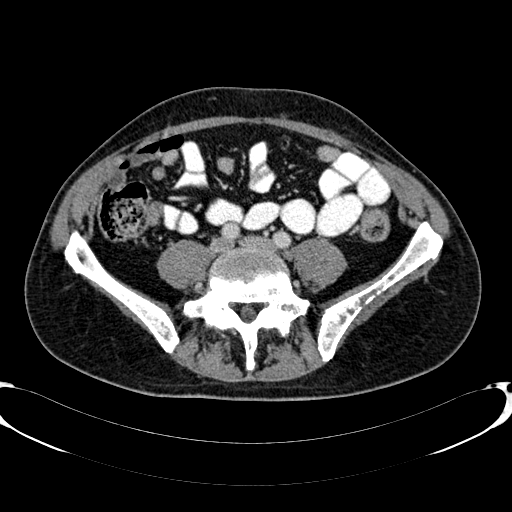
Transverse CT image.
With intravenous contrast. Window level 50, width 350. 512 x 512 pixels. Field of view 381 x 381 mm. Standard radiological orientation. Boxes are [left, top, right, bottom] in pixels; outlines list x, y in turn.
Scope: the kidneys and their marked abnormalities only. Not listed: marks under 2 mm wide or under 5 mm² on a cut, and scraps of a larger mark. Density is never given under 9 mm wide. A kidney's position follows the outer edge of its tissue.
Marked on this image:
This slice is roughly 6 cm below the level of the kidneys and shows no kidney.